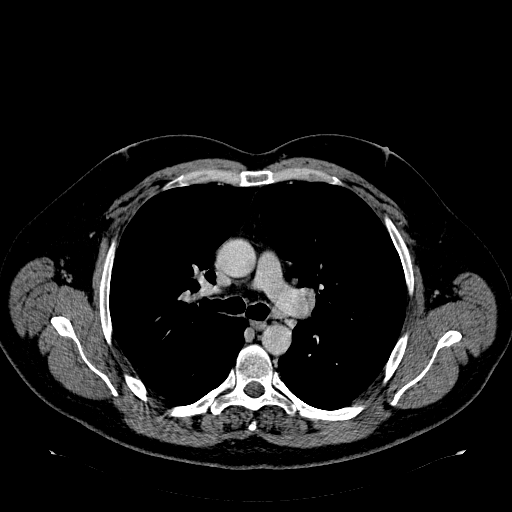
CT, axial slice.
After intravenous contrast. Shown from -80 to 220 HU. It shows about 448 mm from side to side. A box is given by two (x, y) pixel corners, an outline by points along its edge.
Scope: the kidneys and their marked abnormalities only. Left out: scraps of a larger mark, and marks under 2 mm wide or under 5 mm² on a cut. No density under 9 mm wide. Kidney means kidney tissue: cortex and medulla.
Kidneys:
This slice is roughly 18 cm above the level of the kidneys and shows no kidney.